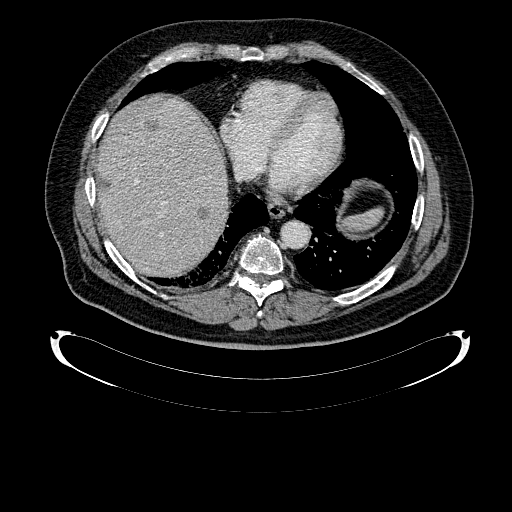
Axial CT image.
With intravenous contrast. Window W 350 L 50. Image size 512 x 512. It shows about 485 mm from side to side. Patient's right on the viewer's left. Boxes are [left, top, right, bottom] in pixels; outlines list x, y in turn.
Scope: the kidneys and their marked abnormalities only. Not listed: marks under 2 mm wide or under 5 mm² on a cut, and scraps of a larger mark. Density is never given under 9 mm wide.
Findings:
The slice lies above the level of the kidneys, by roughly 8 cm; no kidney tissue is cut.